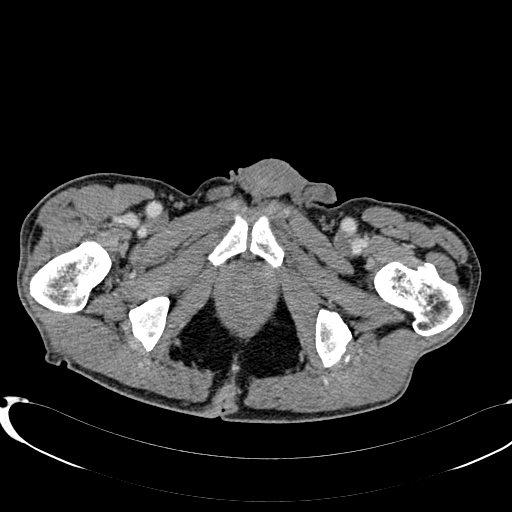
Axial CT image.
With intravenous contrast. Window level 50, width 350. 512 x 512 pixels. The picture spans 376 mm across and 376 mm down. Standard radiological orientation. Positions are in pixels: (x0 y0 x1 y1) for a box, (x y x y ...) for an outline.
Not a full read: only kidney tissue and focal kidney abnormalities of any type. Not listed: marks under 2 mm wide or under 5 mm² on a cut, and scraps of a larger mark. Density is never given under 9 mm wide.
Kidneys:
This slice is roughly 22 cm below the level of the kidneys and shows no kidney.